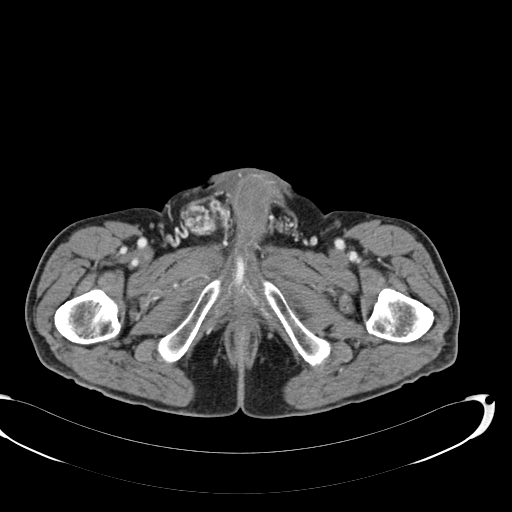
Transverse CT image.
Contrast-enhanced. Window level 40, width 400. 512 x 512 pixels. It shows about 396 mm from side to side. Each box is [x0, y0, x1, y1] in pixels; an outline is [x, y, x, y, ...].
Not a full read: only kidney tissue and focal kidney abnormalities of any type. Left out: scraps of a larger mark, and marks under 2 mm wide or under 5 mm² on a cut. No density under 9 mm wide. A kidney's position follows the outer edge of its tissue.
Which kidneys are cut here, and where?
The slice lies below the level of the kidney, by roughly 22 cm; no kidney tissue is cut.
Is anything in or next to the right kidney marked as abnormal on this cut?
No.
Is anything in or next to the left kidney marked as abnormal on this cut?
No.